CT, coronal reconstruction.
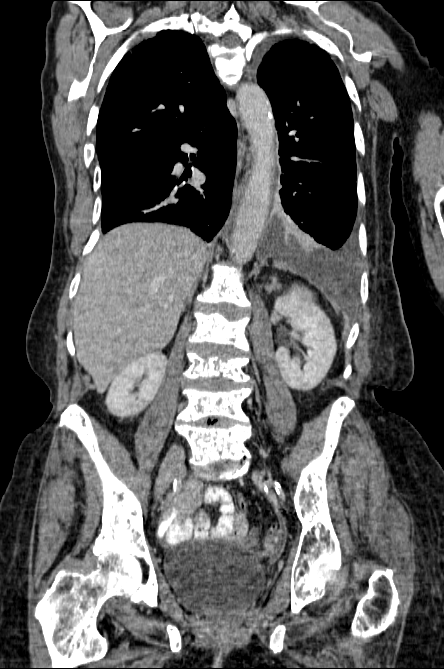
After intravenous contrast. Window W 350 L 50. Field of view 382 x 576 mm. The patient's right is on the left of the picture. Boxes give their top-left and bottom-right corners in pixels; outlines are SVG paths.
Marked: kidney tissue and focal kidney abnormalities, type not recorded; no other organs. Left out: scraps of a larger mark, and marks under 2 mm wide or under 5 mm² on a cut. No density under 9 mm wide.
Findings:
Right kidney tissue: outline M150 352H162L167 357L166 371L154 399L142 411L130 418H119L111 414L107 409L106 397L112 381L127 364L138 357H141Z. Left kidney tissue: outline M287 294H295L297 296L308 298L313 303H315L330 320L331 325L333 327V333L337 341L336 354L333 364L331 365L329 371L327 372L319 385L307 392L295 390L287 385L279 371L275 356L279 347L289 348L291 357L300 362V369L301 371L305 365V361L303 356L308 351V350L302 344L303 334L296 333L293 331L291 327V318L276 311L275 305L278 298L280 296H285Z.
The left kidney shows no marked focal abnormality here.